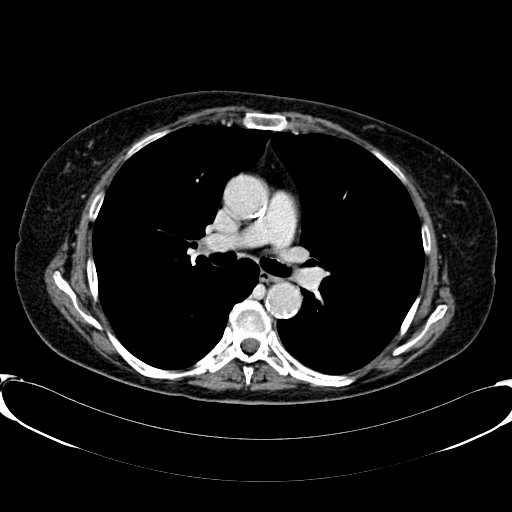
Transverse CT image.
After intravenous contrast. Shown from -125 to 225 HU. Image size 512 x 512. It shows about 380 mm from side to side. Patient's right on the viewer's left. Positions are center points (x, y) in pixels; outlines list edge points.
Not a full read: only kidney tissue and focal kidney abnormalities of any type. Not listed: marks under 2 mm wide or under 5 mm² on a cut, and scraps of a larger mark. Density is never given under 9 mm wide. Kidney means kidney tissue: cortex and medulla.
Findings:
No kidney is on this slice, which lies about 18 cm above the level of the kidney.